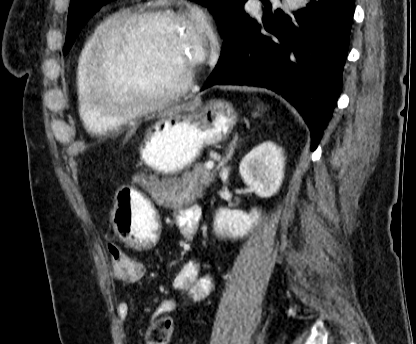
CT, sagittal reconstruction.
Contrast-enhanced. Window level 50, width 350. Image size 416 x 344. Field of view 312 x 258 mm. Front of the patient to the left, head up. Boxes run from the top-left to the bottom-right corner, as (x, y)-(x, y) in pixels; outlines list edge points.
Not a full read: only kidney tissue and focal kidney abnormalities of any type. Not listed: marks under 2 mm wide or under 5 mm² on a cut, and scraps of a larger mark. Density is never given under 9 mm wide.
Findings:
Left kidney tissue: in two parts, outline (220, 208) (239, 209) (246, 213) (257, 208) (260, 210) (260, 216) (253, 227) (244, 236) (240, 236) (238, 238) (223, 238) (216, 234) (214, 228) (215, 219) (217, 216) (216, 213) and outline (264, 142) (272, 142) (277, 145) (282, 150) (282, 155) (284, 158) (281, 186) (278, 191) (273, 196) (270, 197) (260, 197) (255, 194) (239, 174) (239, 166) (243, 157) (256, 146).
No focal lesion is recorded in the left kidney on this cut.